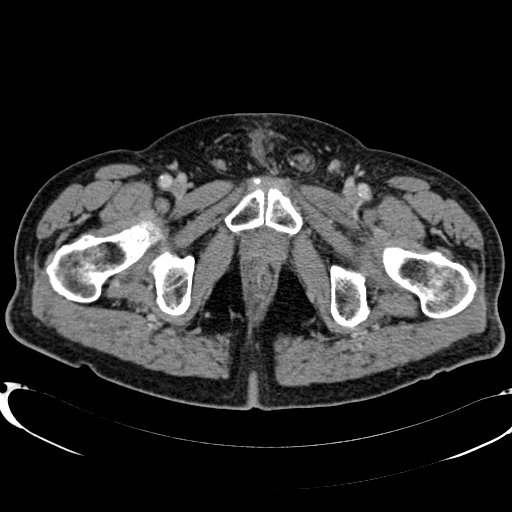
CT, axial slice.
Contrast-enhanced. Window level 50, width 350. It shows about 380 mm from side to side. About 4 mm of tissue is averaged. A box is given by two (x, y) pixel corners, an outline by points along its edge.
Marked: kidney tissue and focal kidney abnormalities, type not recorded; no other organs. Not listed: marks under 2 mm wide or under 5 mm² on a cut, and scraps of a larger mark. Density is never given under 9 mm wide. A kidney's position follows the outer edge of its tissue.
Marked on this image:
The slice lies below the level of the kidney, by about 17 cm; no kidney tissue is cut.